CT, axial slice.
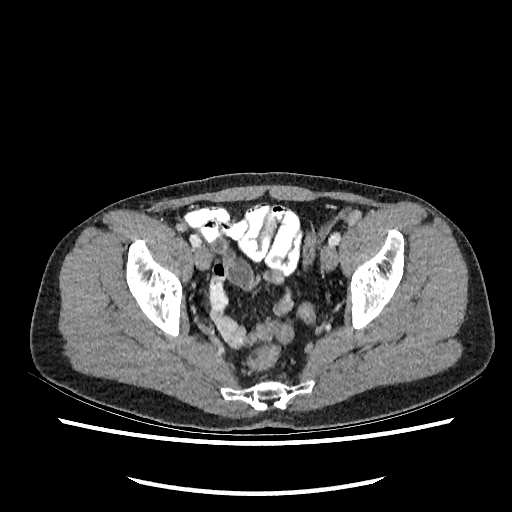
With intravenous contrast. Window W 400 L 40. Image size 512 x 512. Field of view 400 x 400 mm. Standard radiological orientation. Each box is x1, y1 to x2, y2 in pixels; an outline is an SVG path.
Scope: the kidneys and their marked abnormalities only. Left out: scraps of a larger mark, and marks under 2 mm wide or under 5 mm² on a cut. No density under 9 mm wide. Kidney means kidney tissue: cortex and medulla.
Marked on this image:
The slice lies below the level of the kidneys, by roughly 14 cm; no kidney tissue is cut.